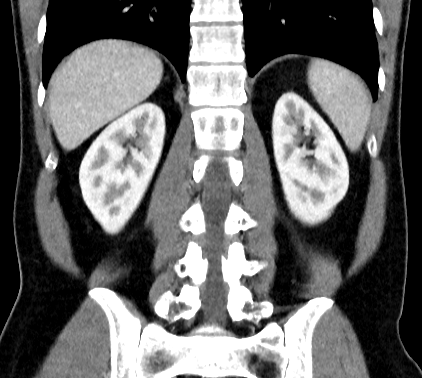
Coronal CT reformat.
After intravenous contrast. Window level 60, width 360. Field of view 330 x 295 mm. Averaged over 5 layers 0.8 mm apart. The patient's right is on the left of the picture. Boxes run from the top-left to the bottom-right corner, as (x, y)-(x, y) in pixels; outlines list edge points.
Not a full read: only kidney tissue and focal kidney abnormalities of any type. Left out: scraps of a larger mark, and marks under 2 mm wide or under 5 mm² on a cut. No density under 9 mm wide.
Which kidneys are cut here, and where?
Right kidney (77, 100)-(167, 235). Left kidney tissue: (270, 89)-(351, 227).
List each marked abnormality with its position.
No focal abnormality is marked in either kidney on this image.